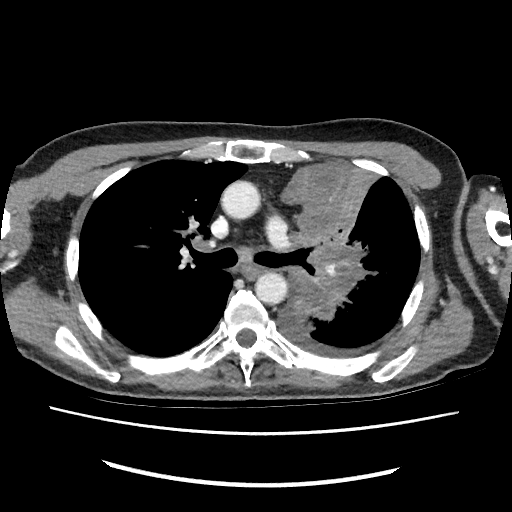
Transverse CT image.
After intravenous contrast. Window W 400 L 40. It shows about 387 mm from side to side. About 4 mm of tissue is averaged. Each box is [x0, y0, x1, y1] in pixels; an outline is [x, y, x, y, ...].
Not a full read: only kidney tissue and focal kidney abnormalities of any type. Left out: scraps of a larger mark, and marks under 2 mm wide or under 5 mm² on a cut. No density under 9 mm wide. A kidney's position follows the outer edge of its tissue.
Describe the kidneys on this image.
This slice is roughly 18 cm above the level of the kidney and shows no kidney.